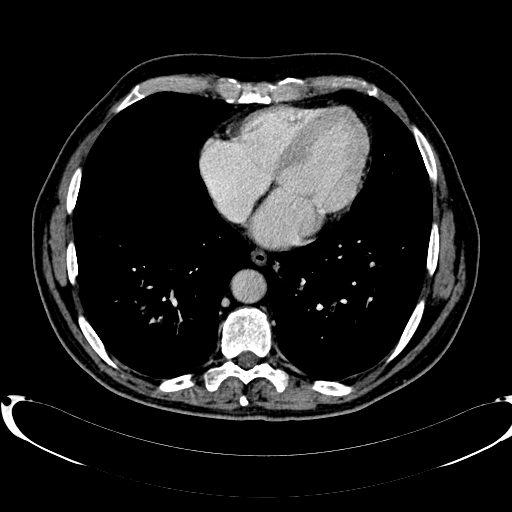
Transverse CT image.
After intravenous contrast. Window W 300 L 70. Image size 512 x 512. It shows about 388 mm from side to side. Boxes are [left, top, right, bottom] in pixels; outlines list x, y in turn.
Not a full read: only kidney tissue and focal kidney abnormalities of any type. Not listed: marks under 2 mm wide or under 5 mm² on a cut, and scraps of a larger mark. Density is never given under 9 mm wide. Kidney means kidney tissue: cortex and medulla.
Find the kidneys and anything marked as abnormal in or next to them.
The slice lies above the level of the kidneys, by roughly 11 cm; no kidney tissue is cut.